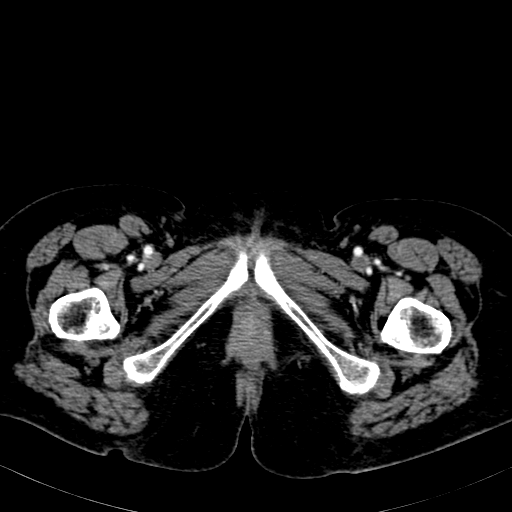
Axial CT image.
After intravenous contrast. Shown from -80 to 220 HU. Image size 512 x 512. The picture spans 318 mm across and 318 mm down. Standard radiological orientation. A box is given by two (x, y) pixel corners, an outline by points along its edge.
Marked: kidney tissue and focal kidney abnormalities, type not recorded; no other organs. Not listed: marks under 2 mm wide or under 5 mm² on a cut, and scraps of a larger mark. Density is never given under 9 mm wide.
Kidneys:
This slice is about 24 cm below the level of the kidneys and shows no kidney.